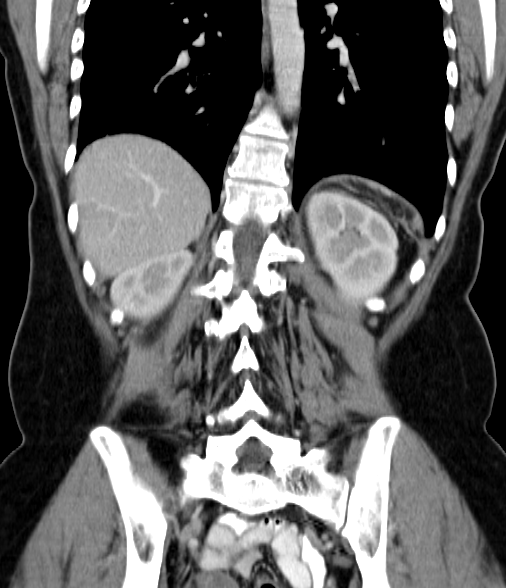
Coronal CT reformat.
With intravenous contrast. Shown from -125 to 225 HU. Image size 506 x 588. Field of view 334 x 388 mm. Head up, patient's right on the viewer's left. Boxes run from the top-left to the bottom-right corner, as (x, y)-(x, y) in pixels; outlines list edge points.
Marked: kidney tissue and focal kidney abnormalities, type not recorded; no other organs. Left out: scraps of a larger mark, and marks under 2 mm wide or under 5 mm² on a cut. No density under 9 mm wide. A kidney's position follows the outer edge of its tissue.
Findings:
Right kidney tissue: (109, 248)-(195, 323). The left renal parenchyma is at (305, 189)-(399, 306).
No focal abnormality is marked in either kidney on this image.